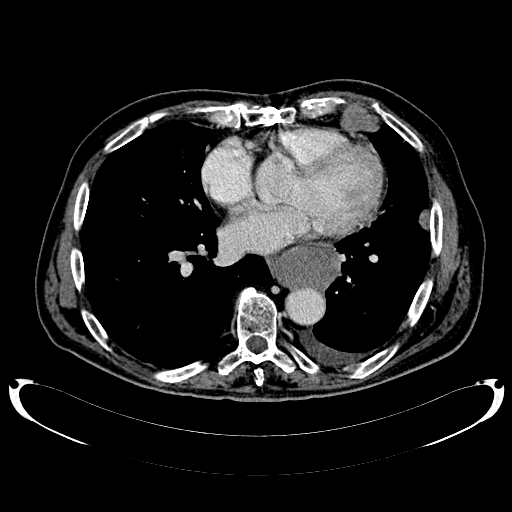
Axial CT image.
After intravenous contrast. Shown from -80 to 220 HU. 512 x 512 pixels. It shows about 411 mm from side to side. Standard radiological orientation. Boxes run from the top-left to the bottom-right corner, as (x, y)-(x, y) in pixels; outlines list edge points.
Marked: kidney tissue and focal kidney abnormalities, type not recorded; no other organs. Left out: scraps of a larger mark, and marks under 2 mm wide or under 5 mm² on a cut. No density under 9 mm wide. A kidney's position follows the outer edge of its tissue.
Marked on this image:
The slice lies above the level of the kidneys, by roughly 10 cm; no kidney tissue is cut.